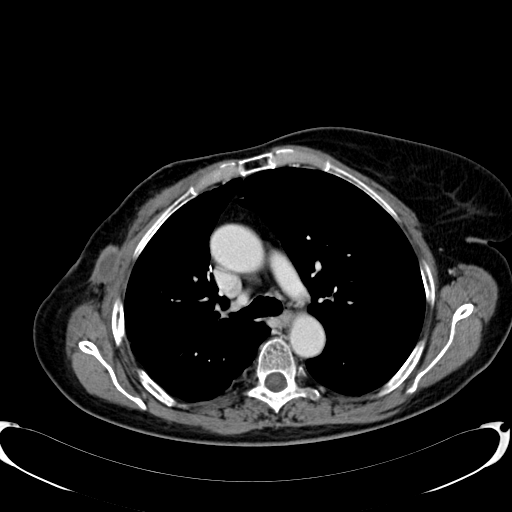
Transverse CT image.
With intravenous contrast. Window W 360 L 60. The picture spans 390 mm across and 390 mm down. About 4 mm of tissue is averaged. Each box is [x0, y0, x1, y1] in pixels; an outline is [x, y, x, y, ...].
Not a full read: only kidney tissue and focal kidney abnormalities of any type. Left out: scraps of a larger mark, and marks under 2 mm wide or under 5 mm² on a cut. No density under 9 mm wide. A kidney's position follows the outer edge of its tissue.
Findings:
The slice lies above the level of the kidney, by about 18 cm; no kidney tissue is cut.